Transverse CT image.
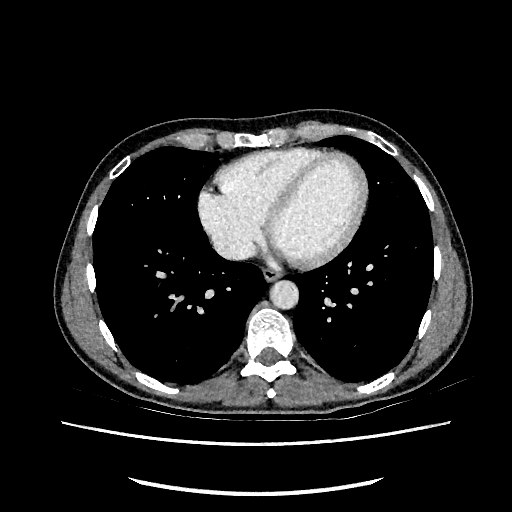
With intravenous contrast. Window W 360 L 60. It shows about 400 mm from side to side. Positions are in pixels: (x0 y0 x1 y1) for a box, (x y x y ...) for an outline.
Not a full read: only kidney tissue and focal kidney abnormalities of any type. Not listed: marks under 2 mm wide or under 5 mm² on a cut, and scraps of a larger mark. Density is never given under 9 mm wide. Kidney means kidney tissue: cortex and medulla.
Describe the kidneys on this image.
This slice is roughly 9 cm above the level of the kidneys and shows no kidney.